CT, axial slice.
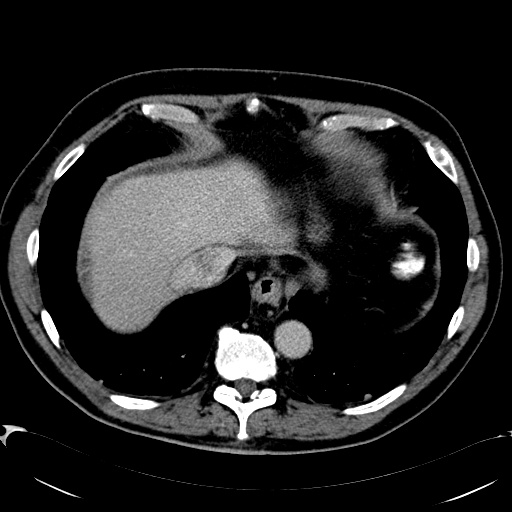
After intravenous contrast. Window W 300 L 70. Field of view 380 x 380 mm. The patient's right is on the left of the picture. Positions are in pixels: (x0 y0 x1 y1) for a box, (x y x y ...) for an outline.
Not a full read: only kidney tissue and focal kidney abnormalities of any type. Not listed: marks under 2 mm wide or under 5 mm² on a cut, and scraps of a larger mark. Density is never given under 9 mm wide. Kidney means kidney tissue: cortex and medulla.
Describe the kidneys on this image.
The slice lies above the level of the kidney, by about 6 cm; no kidney tissue is cut.